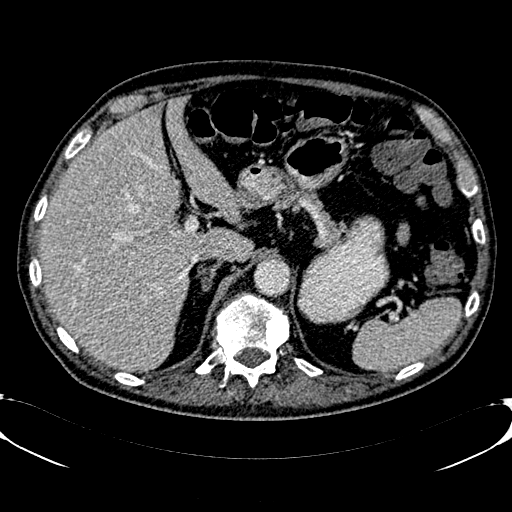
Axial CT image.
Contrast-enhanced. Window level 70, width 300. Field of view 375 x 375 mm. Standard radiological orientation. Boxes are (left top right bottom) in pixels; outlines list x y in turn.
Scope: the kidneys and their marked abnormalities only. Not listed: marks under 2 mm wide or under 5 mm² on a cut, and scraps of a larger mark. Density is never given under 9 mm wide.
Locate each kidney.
The slice lies above the level of the kidneys, by less than 3 cm; no kidney tissue is cut.
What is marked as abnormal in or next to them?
None.